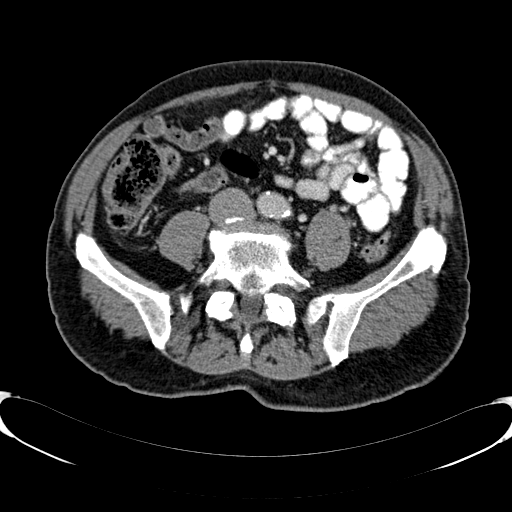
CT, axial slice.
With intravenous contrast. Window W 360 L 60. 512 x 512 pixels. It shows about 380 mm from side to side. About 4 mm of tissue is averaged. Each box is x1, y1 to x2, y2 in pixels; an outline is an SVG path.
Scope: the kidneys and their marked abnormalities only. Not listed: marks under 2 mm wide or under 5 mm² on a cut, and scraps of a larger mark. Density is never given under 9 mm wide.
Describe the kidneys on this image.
No kidney is on this slice, which lies roughly 3 cm below the level of the kidneys.